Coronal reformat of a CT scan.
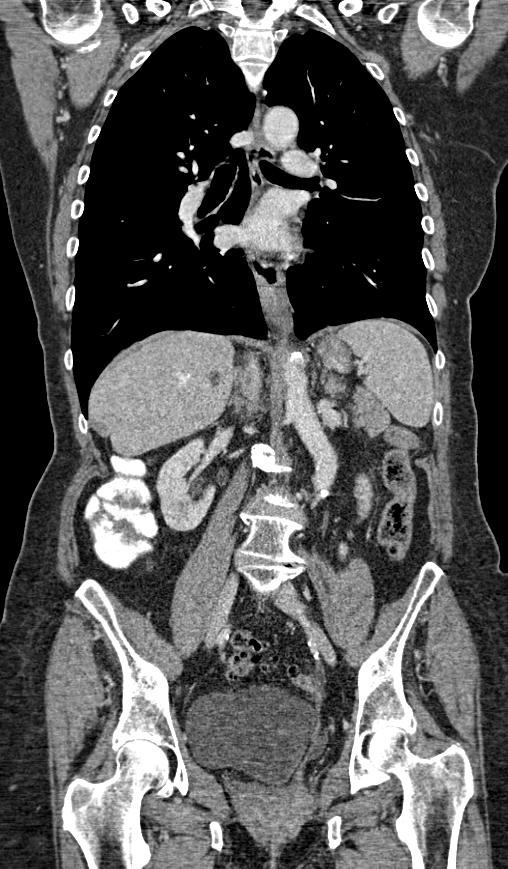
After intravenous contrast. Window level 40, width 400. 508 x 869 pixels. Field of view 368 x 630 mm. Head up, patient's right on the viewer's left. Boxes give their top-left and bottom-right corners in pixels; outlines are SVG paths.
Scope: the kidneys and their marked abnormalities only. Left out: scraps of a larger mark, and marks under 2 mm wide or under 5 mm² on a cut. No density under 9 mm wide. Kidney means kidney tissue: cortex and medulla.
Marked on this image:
Right kidney tissue: x1=153 y1=437 x2=217 y2=533. The left kidney is not seen on this cut.
No focal abnormality is marked in the right kidney on this image.